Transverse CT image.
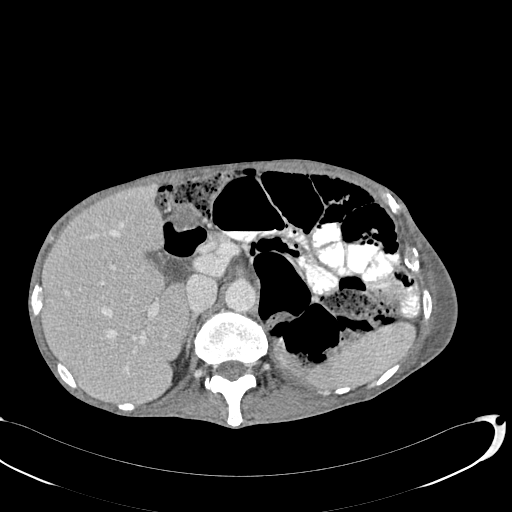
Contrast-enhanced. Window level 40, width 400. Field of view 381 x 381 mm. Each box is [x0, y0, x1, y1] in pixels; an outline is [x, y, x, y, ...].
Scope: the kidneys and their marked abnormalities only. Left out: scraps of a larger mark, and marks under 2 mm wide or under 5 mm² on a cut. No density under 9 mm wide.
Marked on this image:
The slice lies above the level of the kidney, by less than 3 cm; no kidney tissue is cut.